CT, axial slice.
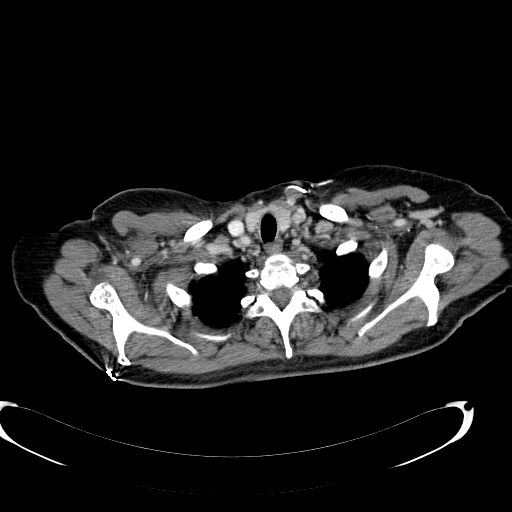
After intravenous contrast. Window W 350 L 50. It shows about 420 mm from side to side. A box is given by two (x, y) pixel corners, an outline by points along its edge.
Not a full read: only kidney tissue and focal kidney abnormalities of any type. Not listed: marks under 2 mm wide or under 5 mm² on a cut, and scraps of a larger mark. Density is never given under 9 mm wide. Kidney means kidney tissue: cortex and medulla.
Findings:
This slice is about 24 cm above the level of the kidneys and shows no kidney.